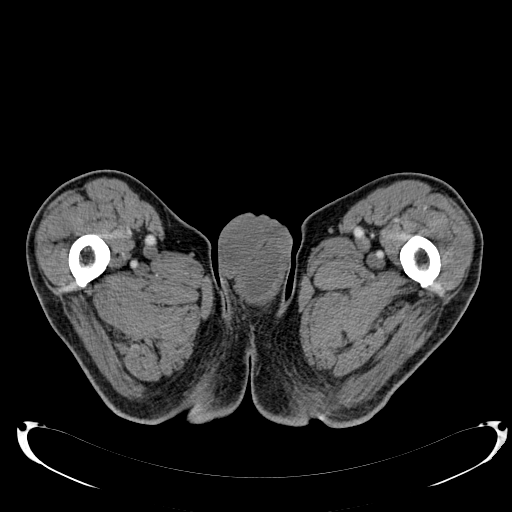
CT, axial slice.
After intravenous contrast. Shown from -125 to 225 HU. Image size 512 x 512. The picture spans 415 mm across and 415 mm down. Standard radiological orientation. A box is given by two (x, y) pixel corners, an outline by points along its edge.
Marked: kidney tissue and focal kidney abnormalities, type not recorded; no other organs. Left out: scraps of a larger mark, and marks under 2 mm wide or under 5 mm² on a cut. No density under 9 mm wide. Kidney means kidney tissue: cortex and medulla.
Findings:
The slice lies below the level of the kidneys, by about 27 cm; no kidney tissue is cut.